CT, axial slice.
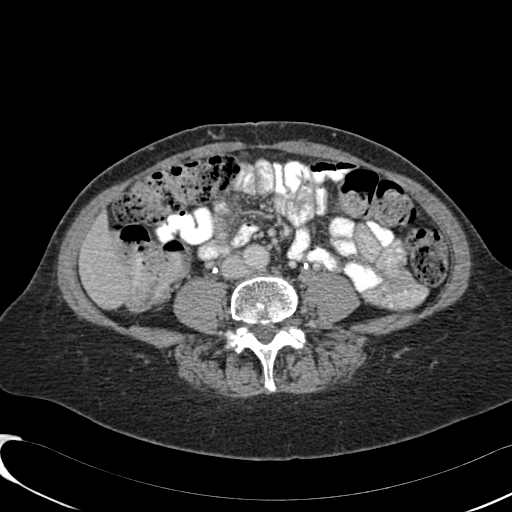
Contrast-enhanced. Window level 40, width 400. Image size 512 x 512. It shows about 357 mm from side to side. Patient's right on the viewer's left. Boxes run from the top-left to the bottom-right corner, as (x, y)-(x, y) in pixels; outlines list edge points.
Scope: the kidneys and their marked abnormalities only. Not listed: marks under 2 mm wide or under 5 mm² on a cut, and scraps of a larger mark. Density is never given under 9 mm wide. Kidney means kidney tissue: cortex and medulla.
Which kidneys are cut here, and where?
The slice lies below the level of the kidneys, by less than 3 cm; no kidney tissue is cut.
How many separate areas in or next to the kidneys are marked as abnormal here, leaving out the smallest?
None.